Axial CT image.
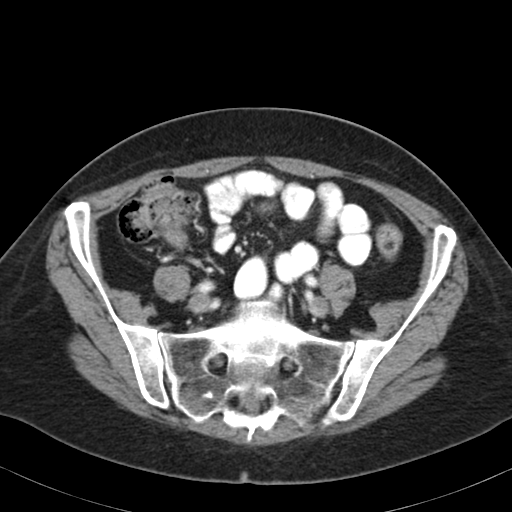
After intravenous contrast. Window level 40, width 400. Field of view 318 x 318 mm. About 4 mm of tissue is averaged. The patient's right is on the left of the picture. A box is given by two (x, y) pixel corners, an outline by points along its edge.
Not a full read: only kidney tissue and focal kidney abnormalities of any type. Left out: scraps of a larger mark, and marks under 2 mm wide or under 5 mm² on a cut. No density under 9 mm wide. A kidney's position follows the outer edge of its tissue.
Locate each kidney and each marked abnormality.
This slice is roughly 9 cm below the level of the kidneys and shows no kidney.